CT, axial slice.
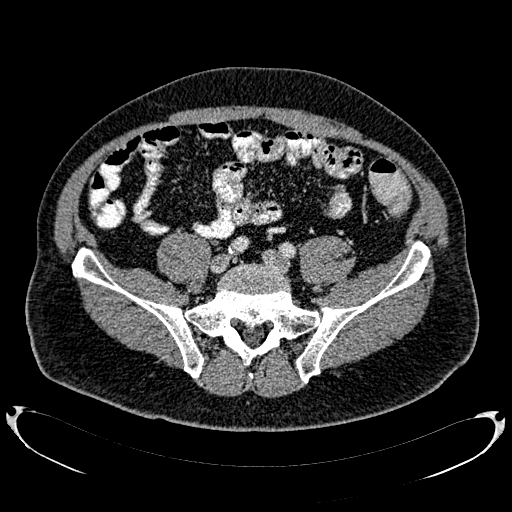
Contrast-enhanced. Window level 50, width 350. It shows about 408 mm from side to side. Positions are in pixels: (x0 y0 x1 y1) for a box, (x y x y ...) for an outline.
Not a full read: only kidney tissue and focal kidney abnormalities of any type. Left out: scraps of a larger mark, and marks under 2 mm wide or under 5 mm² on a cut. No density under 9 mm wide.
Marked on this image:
The slice lies below the level of the kidneys, by about 3 cm; no kidney tissue is cut.